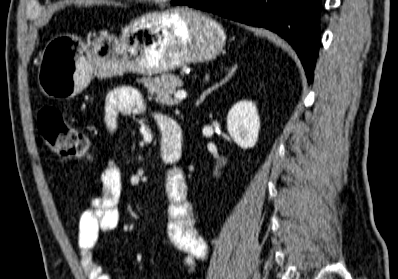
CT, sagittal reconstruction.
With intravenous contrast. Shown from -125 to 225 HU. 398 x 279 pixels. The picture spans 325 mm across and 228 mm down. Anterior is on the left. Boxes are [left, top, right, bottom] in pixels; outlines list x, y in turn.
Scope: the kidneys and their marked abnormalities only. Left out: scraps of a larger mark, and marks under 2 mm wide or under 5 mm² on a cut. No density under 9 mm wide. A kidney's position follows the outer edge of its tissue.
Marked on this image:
The left renal parenchyma is at [225, 97, 261, 151].
No focal abnormality is recorded in the left kidney on this cut.